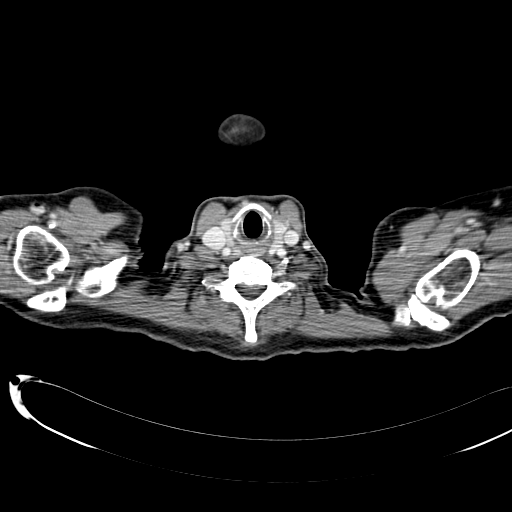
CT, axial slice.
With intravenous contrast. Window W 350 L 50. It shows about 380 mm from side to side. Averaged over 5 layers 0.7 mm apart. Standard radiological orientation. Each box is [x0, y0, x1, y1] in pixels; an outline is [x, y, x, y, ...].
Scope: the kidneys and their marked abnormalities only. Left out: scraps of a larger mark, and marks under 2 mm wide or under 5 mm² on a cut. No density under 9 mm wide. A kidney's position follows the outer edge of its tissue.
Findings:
This slice is roughly 27 cm above the level of the kidneys and shows no kidney.